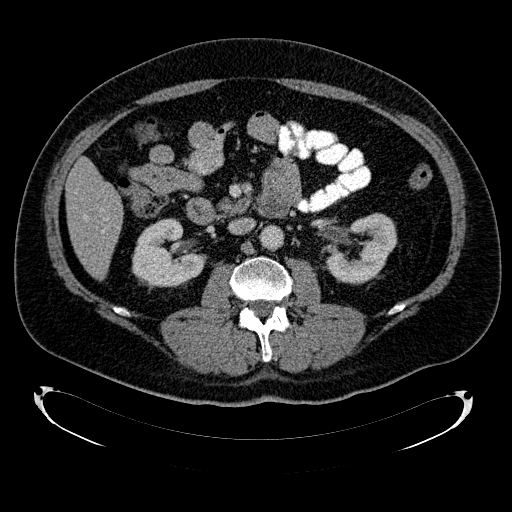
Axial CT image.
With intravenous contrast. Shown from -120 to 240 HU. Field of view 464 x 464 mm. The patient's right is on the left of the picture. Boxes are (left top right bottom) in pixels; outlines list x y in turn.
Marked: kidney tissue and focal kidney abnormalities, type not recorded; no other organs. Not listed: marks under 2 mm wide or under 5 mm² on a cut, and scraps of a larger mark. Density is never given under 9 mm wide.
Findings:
The right renal parenchyma is at (130 216 209 290), cut through its mid portion. The left renal parenchyma is at (325 212 399 286).
No focal abnormality is marked in either kidney on this image.